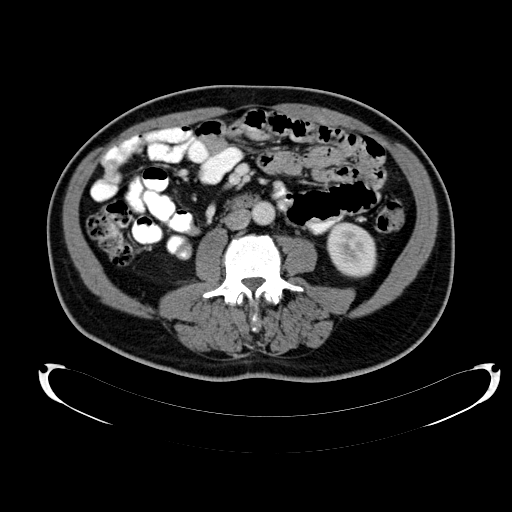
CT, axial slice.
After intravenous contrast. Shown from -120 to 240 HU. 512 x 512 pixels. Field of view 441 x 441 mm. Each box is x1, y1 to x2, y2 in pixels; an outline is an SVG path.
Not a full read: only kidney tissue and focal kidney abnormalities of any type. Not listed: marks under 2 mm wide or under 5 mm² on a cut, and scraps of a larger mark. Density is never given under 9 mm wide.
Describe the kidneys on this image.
This cut lies at the very end of the right kidney. Left kidney x1=325 y1=221 x2=378 y2=278, at the level of its lower pole.
No focal abnormality is marked in the left kidney on this image.